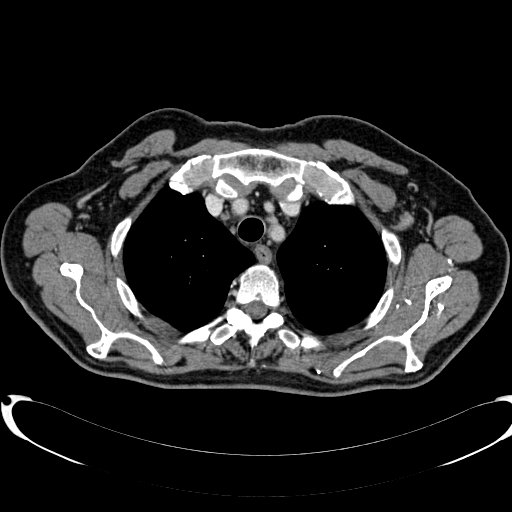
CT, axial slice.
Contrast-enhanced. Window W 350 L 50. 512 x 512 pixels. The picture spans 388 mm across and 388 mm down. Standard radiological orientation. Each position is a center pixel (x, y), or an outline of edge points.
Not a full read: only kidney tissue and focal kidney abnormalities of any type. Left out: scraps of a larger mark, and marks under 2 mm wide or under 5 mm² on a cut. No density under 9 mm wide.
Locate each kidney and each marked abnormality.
The slice lies above the level of the kidneys, by roughly 25 cm; no kidney tissue is cut.